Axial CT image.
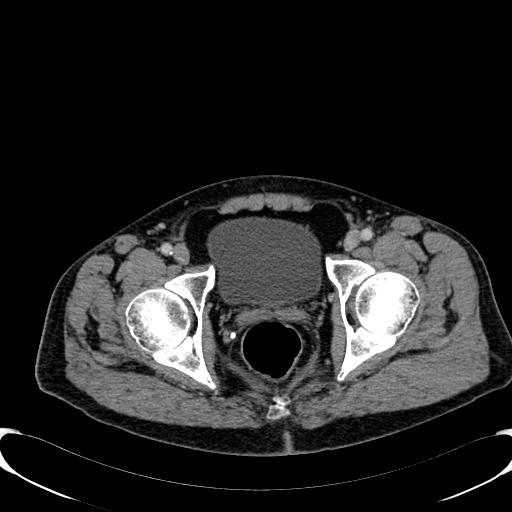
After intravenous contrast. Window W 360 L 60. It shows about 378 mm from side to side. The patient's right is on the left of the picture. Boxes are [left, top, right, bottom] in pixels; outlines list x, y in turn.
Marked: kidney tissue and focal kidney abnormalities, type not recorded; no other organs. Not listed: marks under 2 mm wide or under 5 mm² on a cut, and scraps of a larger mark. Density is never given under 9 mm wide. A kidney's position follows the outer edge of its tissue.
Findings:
This slice is roughly 15 cm below the level of the kidney and shows no kidney.